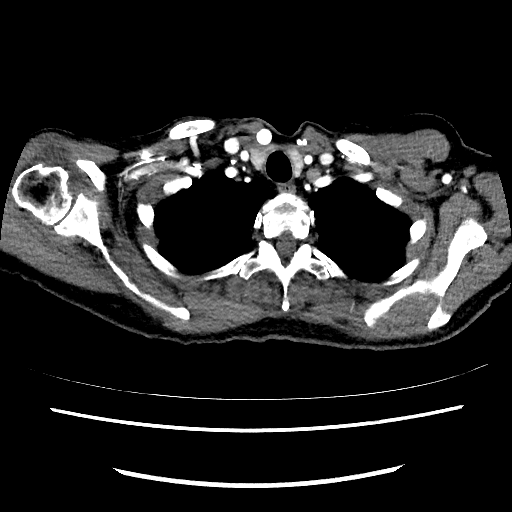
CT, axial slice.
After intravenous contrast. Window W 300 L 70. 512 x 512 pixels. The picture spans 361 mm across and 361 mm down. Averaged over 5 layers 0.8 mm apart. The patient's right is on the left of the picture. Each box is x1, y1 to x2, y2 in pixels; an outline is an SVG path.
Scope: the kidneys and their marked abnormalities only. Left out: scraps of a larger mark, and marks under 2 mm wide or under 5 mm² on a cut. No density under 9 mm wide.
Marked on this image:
The slice lies above the level of the kidneys, by roughly 21 cm; no kidney tissue is cut.